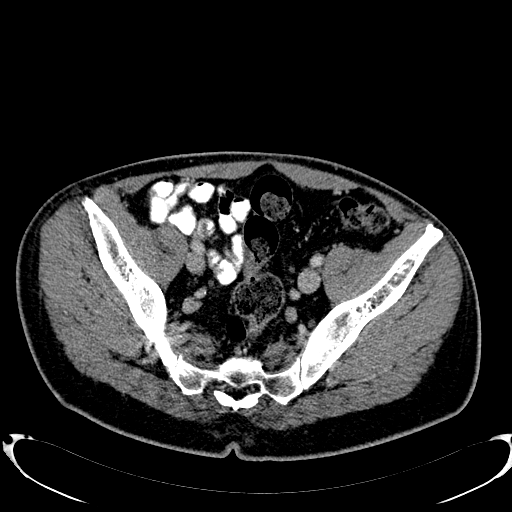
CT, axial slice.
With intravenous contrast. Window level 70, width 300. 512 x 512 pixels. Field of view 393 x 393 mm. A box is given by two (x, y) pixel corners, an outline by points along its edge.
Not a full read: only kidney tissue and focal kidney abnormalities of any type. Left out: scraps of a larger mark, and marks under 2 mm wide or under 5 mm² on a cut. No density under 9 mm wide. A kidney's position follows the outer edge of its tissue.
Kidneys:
This slice is about 10 cm below the level of the kidneys and shows no kidney.